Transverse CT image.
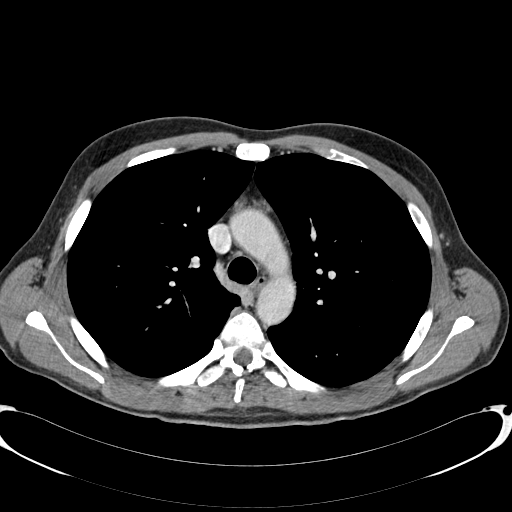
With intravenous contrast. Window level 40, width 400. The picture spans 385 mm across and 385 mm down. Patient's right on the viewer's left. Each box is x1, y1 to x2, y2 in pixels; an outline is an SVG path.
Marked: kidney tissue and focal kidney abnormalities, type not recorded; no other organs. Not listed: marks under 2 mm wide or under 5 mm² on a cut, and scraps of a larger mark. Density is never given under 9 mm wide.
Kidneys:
No kidney is on this slice, which lies about 21 cm above the level of the kidneys.